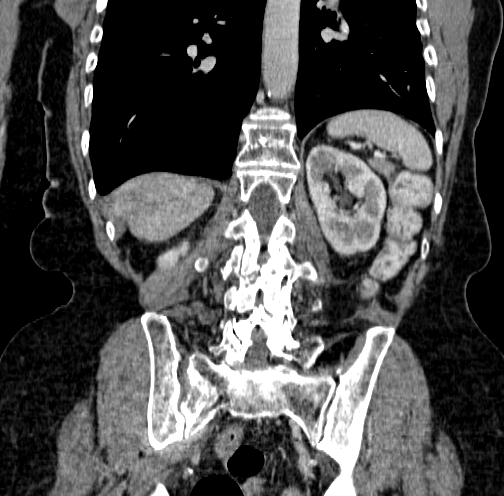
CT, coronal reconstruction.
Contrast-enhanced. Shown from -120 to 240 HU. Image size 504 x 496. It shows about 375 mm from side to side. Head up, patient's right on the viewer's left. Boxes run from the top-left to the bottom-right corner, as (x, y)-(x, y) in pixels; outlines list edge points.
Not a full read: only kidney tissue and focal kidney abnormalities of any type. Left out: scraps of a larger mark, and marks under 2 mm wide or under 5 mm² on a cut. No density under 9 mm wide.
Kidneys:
Right kidney tissue: outline (180, 246) (187, 246) (188, 247) (188, 252) (183, 258) (180, 258) (177, 260) (174, 263) (173, 266) (165, 266) (163, 268) (159, 268) (157, 266) (157, 259) (161, 254) (164, 252) (171, 252). Left kidney tissue: outline (324, 143) (326, 145) (331, 145) (344, 153) (354, 155) (358, 159) (361, 159) (382, 181) (383, 186) (385, 188) (387, 201) (386, 210) (380, 225) (380, 234) (376, 245) (372, 246) (368, 250) (354, 252) (352, 254) (344, 254) (329, 242) (321, 228) (321, 223) (318, 221) (317, 209) (311, 198) (309, 191) (309, 185) (306, 175) (306, 161) (312, 149).
No abnormality is recorded in either kidney on this cut.